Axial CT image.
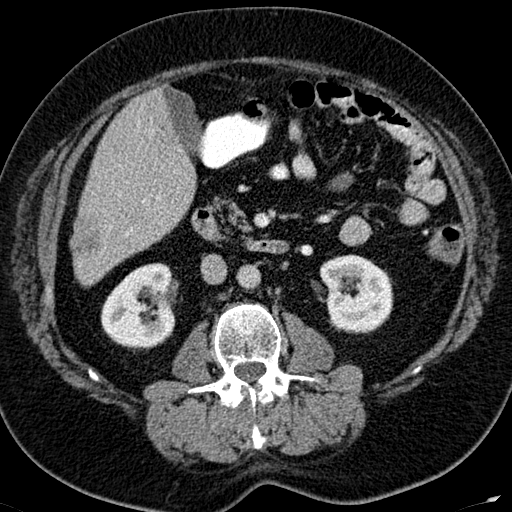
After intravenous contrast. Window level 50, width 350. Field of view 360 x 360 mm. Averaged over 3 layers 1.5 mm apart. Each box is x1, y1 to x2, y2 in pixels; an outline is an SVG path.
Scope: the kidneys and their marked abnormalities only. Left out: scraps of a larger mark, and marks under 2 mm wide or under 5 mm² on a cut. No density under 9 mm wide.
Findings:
The right renal parenchyma is at x1=99 y1=261 x2=176 y2=350. Left kidney x1=318 y1=253 x2=395 y2=333.
No focal abnormality is marked in either kidney on this image.